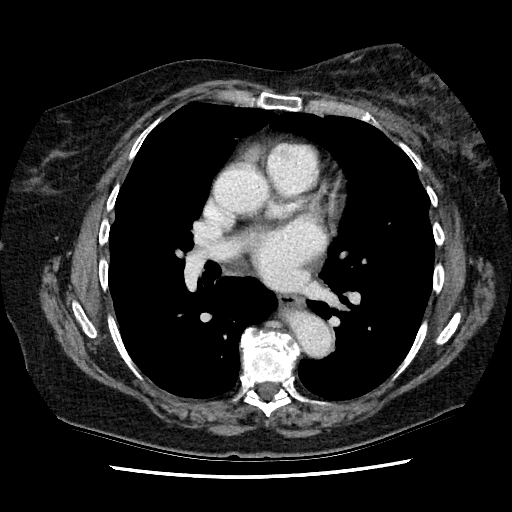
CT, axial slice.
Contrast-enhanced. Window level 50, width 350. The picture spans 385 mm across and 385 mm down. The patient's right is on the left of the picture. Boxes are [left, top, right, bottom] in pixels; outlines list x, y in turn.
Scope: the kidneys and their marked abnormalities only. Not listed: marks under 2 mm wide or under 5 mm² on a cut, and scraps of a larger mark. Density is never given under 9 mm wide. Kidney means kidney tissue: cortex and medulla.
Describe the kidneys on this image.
This slice is roughly 7 cm above the level of the kidneys and shows no kidney.